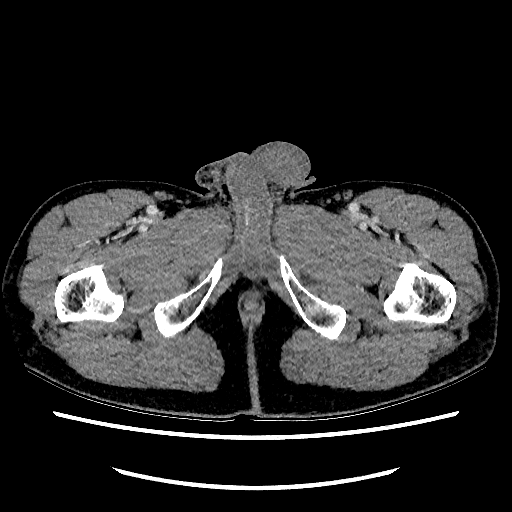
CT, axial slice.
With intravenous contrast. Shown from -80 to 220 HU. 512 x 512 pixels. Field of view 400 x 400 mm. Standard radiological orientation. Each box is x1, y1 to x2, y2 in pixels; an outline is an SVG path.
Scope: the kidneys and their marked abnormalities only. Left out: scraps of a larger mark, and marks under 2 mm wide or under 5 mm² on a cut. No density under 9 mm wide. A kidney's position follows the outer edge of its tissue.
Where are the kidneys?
No kidney is on this slice, which lies roughly 26 cm below the level of the kidneys.
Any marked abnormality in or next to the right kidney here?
No.
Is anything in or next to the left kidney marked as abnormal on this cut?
No.